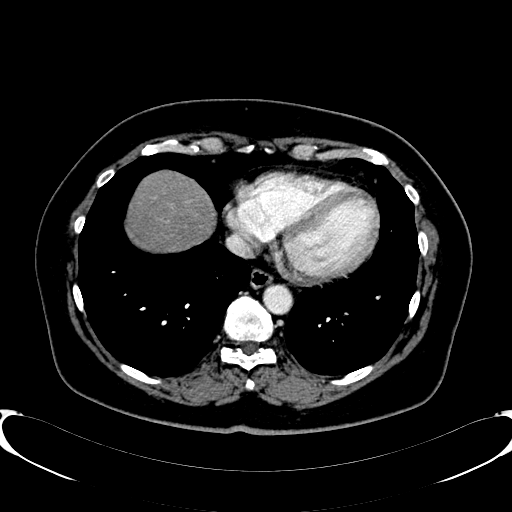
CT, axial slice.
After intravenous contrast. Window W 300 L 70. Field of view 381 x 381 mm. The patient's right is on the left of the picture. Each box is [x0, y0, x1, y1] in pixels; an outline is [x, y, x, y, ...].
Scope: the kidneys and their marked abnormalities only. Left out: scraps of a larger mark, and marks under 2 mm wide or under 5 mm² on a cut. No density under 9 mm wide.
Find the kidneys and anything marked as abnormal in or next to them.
This slice is roughly 8 cm above the level of the kidneys and shows no kidney.